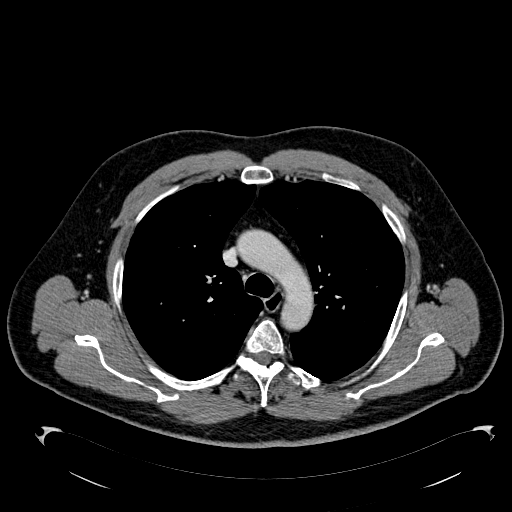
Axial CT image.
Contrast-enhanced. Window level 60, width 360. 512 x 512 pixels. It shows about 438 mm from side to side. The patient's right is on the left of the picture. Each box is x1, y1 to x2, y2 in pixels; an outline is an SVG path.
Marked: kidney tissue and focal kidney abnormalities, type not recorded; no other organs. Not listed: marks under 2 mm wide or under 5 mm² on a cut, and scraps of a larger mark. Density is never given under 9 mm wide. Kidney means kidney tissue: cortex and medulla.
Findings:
No kidney is on this slice, which lies about 20 cm above the level of the kidneys.